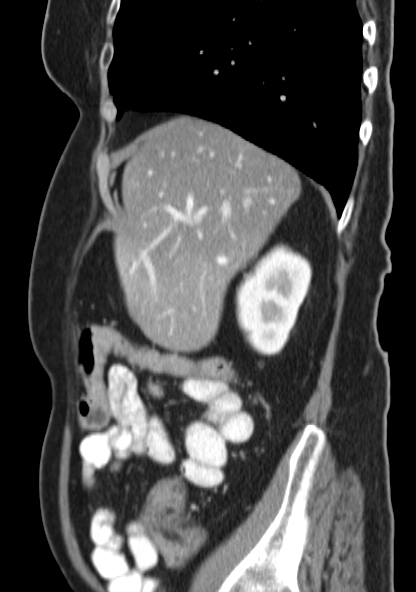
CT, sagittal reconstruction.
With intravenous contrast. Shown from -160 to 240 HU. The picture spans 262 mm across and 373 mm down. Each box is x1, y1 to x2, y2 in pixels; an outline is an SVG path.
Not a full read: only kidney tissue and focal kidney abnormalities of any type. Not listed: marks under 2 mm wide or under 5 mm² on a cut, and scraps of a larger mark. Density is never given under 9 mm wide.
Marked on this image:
Right kidney x1=237 y1=248 x2=312 y2=356.
No focal abnormality is marked in the right kidney on this image.